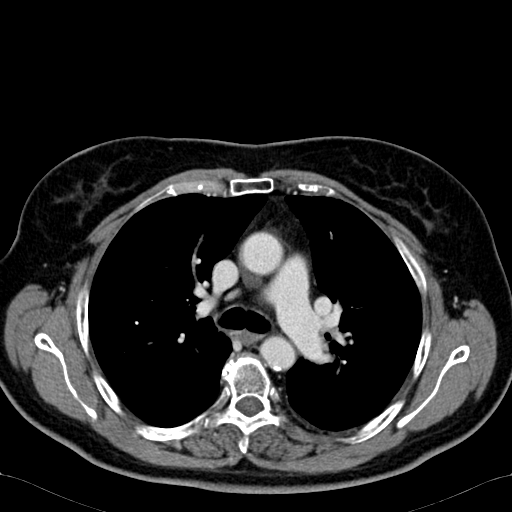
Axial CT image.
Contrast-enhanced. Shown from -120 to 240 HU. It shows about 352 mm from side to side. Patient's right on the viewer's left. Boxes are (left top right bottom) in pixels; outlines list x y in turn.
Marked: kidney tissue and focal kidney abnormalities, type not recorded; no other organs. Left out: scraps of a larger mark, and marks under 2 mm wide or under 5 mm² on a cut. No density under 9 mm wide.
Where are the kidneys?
The slice lies above the level of the kidney, by roughly 17 cm; no kidney tissue is cut.
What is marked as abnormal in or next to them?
None.